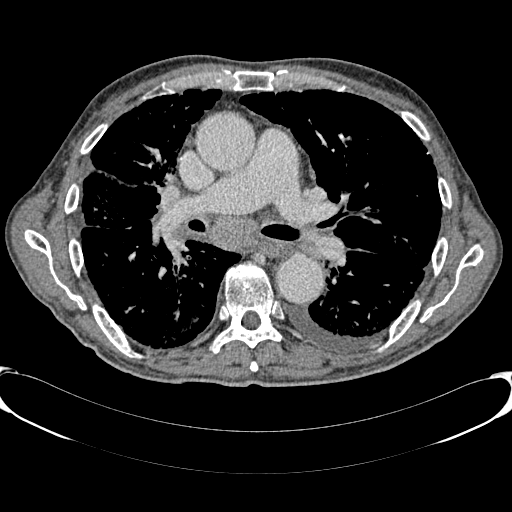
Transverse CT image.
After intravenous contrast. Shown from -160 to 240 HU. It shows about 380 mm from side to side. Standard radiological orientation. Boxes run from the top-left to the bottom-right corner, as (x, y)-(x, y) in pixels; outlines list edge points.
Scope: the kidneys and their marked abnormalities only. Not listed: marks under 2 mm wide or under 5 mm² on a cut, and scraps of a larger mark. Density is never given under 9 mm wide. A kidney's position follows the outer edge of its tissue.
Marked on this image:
This slice is about 14 cm above the level of the kidneys and shows no kidney.